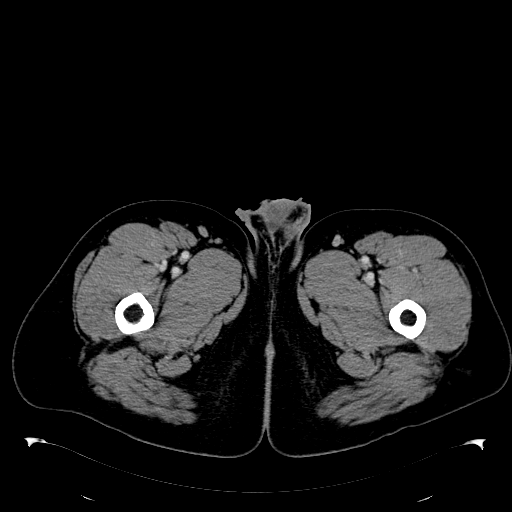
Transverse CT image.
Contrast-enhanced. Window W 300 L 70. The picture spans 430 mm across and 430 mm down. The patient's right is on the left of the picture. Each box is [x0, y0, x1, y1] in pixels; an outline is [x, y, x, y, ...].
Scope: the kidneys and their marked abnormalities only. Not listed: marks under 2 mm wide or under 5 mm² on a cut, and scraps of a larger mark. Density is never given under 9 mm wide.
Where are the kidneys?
No kidney is on this slice, which lies about 30 cm below the level of the kidneys.
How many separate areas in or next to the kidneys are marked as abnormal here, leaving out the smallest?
None.